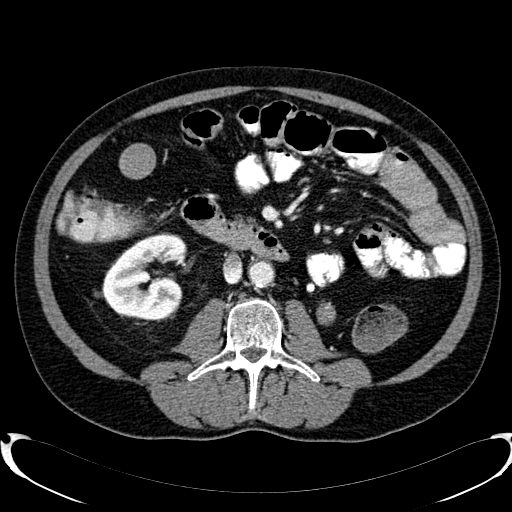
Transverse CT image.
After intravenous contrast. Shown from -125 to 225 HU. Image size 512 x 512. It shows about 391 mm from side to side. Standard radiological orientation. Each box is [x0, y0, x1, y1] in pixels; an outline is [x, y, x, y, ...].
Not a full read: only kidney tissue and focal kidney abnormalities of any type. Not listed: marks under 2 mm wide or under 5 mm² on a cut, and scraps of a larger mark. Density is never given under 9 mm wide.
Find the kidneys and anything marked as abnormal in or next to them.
The right renal parenchyma is at [101, 232, 187, 323], at the level of its interpolar region. The left kidney is absent.
| Finding | Site and notes | Size | Density | Location |
|---|---|---|---|---|
| abnormality, right kidney | posteromedial part | 6 x 5 mm | - | [167, 293, 176, 302] |